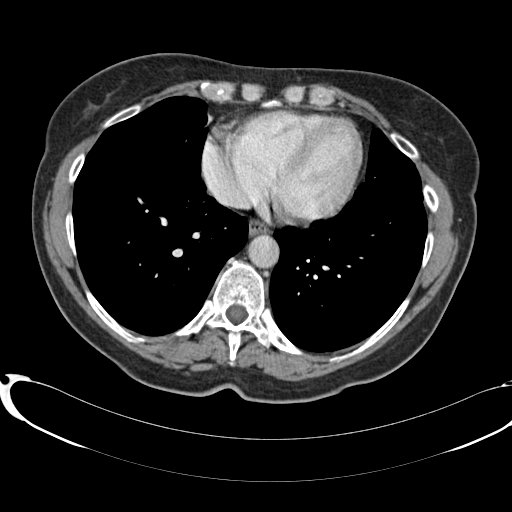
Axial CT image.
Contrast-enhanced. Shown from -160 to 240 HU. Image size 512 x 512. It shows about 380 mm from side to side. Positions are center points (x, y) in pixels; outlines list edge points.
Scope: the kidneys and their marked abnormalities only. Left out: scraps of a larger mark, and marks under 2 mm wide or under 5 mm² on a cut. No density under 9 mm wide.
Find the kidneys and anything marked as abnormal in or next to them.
No kidney is on this slice, which lies roughly 10 cm above the level of the kidneys.